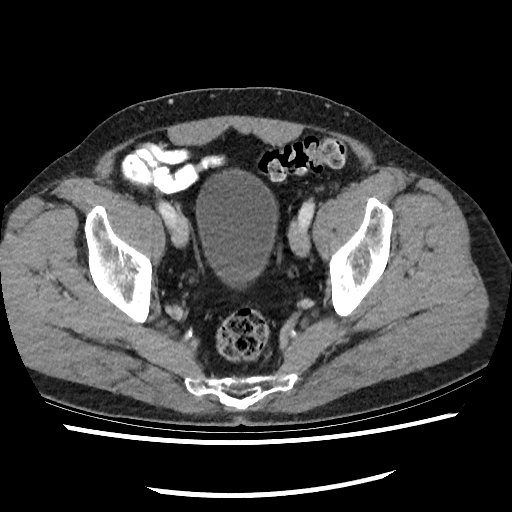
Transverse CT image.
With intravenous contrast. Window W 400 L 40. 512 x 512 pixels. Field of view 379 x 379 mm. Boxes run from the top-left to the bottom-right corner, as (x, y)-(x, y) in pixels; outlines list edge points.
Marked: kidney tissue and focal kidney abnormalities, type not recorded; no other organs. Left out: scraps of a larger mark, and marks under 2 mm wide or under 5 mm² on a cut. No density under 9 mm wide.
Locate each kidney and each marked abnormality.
The slice lies below the level of the kidneys, by about 14 cm; no kidney tissue is cut.